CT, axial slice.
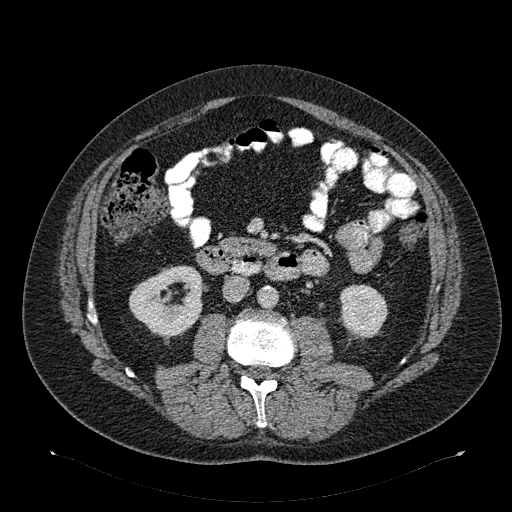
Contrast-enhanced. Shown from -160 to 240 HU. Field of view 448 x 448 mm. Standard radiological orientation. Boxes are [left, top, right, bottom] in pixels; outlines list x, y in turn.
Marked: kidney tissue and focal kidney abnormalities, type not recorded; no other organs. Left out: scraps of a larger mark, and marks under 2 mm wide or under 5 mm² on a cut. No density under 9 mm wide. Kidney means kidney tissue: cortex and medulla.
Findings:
Right kidney tissue: [127, 265, 204, 337]. Left kidney [338, 282, 389, 338], cut through its lower third.
No lesion is recorded in either kidney on this cut.